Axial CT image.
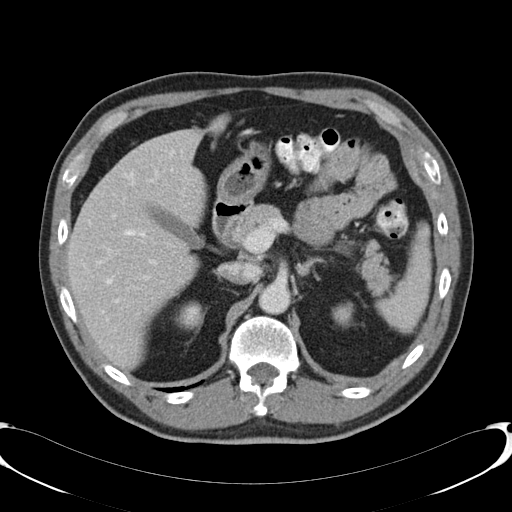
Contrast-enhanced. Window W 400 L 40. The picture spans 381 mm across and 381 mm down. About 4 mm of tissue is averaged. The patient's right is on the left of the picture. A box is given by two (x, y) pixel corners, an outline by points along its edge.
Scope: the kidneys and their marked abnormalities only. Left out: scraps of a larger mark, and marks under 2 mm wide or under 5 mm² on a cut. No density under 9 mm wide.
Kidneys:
The right renal parenchyma is at (179, 304)-(204, 327), cut through its upper third. The left renal parenchyma is at (331, 302)-(356, 325); the slice crosses its upper third.
No focal lesion is recorded in either kidney on this cut.